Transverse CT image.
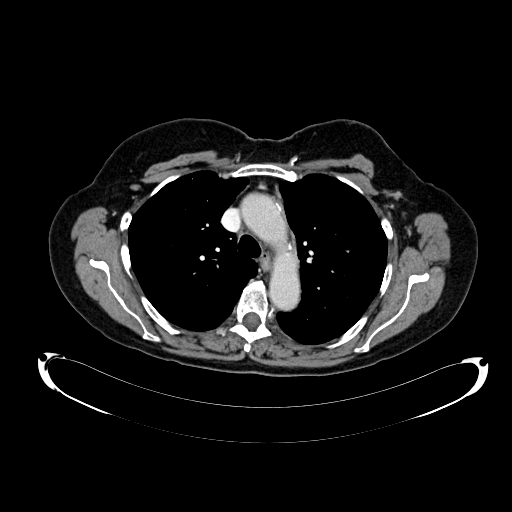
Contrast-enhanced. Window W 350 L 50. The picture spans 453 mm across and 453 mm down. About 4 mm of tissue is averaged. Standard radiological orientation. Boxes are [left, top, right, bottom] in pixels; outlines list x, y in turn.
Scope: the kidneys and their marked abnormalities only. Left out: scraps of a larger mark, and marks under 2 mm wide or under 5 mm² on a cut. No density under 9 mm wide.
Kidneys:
No kidney is on this slice, which lies roughly 19 cm above the level of the kidneys.